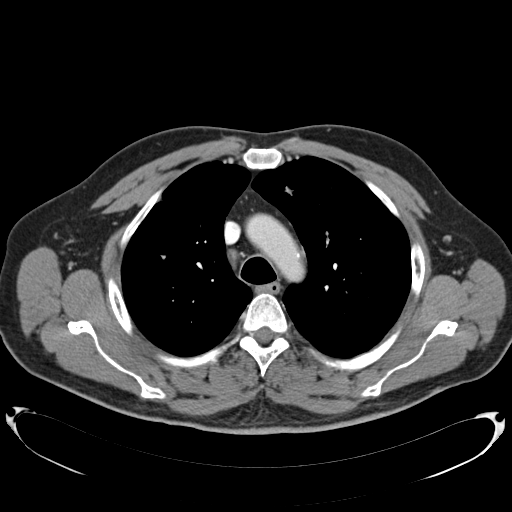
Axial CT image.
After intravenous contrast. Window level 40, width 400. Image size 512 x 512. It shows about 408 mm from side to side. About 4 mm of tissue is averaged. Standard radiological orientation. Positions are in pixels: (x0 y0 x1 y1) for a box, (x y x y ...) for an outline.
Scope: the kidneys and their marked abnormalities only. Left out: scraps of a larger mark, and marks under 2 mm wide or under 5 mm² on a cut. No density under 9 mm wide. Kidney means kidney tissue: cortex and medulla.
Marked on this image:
The slice lies above the level of the kidneys, by roughly 24 cm; no kidney tissue is cut.